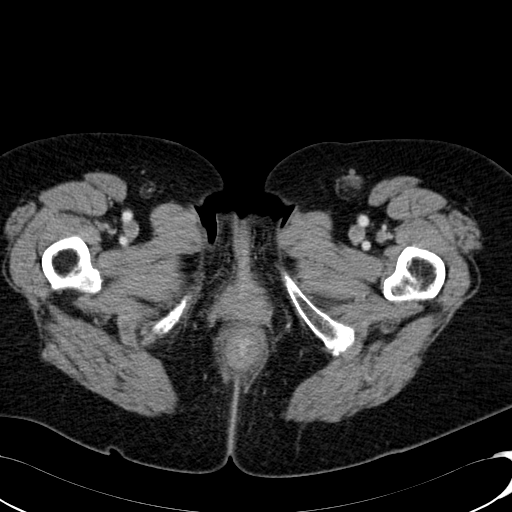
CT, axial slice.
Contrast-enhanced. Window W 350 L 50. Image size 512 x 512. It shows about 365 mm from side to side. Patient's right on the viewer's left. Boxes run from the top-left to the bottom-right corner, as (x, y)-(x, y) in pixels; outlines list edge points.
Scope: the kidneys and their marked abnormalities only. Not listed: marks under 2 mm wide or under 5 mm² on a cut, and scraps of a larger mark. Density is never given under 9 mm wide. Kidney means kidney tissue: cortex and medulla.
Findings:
No kidney is on this slice, which lies roughly 20 cm below the level of the kidneys.